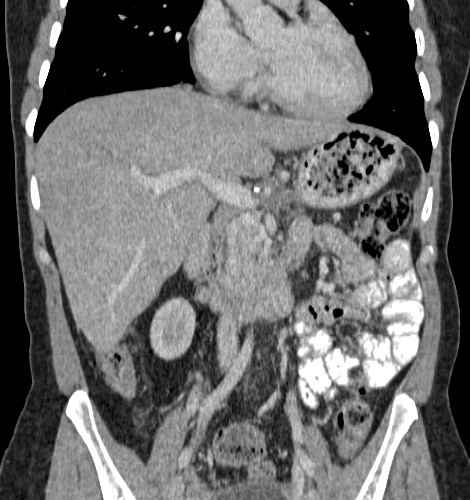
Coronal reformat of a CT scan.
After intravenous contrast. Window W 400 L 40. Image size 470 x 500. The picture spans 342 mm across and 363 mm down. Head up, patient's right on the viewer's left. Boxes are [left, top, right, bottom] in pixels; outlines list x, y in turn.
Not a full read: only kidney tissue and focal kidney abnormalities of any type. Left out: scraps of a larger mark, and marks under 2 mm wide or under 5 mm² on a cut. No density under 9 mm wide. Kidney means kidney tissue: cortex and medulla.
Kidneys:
Right kidney [147, 295, 198, 363]. No left kidney on this image.
No focal abnormality is marked in the right kidney on this image.